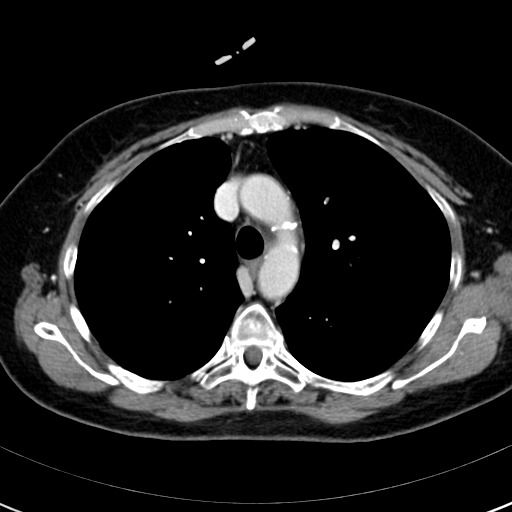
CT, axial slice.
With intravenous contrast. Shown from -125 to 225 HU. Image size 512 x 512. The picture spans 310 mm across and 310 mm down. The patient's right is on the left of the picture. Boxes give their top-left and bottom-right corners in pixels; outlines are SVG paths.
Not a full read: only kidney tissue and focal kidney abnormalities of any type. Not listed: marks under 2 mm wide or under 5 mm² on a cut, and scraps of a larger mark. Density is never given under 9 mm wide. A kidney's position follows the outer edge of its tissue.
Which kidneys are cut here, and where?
The slice lies above the level of the kidneys, by roughly 17 cm; no kidney tissue is cut.
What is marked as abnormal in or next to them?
None.